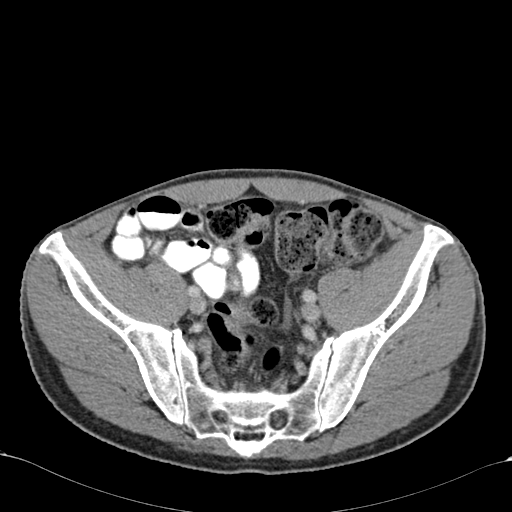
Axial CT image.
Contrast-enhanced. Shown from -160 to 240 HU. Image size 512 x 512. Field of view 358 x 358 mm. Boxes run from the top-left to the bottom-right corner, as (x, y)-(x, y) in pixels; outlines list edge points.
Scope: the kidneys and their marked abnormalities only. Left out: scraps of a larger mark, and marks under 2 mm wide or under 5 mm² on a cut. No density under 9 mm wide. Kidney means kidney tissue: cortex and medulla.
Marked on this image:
No kidney is on this slice, which lies roughly 9 cm below the level of the kidney.